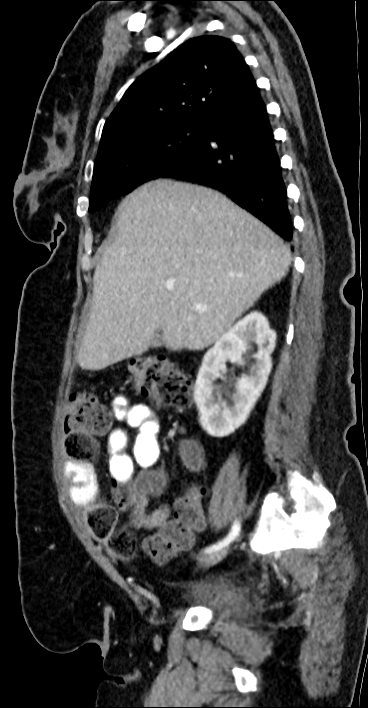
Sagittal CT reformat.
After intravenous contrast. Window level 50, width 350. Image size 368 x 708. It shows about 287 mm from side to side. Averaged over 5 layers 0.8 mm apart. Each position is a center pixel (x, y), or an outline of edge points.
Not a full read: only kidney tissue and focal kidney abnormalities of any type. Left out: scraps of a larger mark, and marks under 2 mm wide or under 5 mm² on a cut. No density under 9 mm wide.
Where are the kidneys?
Right kidney tissue: outline (253, 311) (260, 312) (265, 315) (270, 324) (270, 327) (276, 333) (276, 346) (274, 352) (271, 355) (272, 366) (270, 375) (265, 389) (259, 396) (243, 425) (228, 436) (212, 437) (208, 435) (203, 429) (199, 420) (199, 412) (194, 400) (195, 382) (203, 362) (204, 355) (208, 350) (230, 328).
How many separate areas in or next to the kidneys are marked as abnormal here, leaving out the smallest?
None.
No abnormality is recorded in the right kidney on this cut.